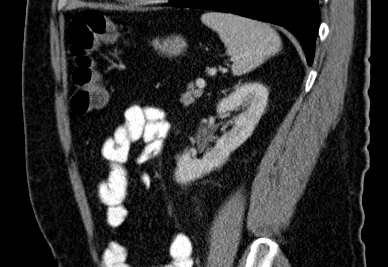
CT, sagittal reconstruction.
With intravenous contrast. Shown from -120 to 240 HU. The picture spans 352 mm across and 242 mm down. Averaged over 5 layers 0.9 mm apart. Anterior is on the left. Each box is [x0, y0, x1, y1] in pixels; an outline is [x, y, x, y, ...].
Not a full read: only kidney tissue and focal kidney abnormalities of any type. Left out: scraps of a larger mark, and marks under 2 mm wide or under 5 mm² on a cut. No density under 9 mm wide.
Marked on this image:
The left renal parenchyma is at [173, 80, 271, 185].
The left kidney shows no marked lesion here.